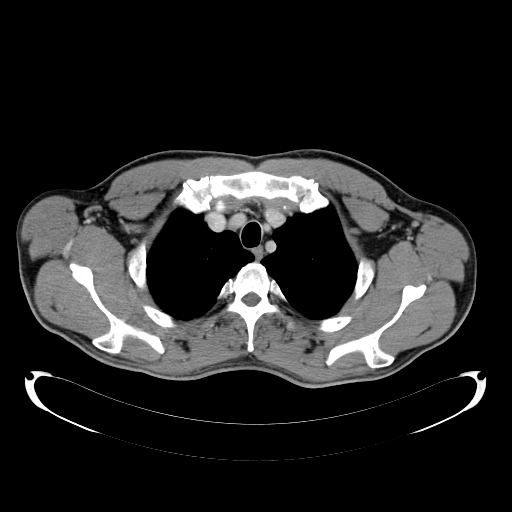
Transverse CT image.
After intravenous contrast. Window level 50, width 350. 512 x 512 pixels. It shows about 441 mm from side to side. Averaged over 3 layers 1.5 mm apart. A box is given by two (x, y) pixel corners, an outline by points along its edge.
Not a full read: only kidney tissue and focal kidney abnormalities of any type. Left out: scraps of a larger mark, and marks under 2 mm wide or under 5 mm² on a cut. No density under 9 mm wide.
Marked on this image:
This slice is about 25 cm above the level of the kidneys and shows no kidney.